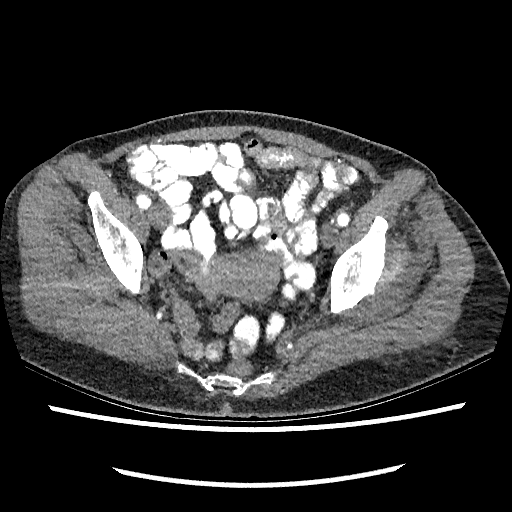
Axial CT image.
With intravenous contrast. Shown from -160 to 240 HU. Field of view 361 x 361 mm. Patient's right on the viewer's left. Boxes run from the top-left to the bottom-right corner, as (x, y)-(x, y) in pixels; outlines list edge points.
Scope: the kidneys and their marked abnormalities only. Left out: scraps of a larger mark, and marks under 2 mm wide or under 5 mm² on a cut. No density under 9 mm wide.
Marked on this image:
This slice is roughly 10 cm below the level of the kidneys and shows no kidney.